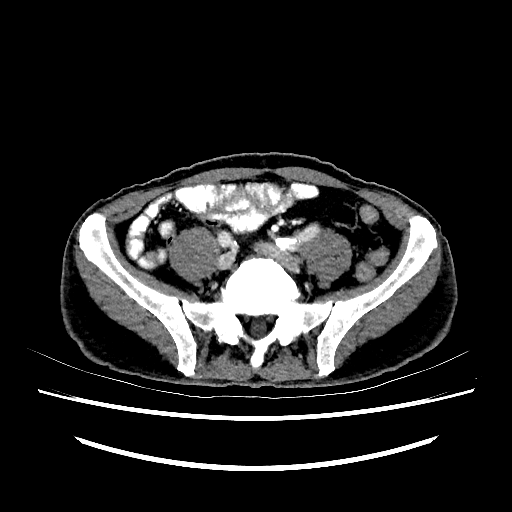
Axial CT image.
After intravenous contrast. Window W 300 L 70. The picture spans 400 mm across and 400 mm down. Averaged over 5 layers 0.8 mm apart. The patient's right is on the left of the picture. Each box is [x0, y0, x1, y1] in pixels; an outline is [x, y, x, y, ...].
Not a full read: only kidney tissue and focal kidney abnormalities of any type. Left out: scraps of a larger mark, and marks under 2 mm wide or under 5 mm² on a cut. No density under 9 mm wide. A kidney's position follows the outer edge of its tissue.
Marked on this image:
The slice lies below the level of the kidneys, by roughly 6 cm; no kidney tissue is cut.